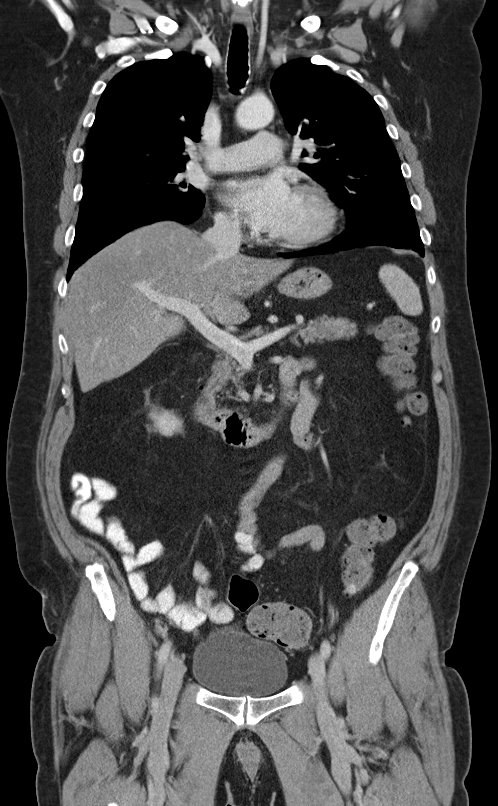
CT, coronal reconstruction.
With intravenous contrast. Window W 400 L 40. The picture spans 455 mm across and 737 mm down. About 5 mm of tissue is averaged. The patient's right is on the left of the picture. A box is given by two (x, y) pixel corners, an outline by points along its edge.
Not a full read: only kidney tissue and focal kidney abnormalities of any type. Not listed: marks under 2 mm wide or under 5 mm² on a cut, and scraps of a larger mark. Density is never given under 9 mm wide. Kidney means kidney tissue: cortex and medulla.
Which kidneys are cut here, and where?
Right kidney tissue: (146, 408)-(185, 437). The left kidney is not seen on this cut.
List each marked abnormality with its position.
No focal abnormality is marked in the right kidney on this image.